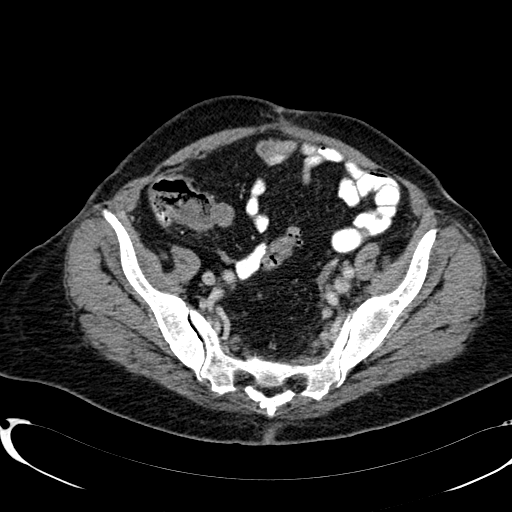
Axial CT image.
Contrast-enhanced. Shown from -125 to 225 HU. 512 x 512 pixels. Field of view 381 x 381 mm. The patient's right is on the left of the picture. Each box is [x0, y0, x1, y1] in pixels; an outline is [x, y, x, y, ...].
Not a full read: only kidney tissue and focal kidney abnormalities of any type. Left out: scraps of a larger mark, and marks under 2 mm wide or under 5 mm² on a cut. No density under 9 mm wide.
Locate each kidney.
This slice is roughly 8 cm below the level of the kidneys and shows no kidney.
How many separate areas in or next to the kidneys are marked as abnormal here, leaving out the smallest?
None.